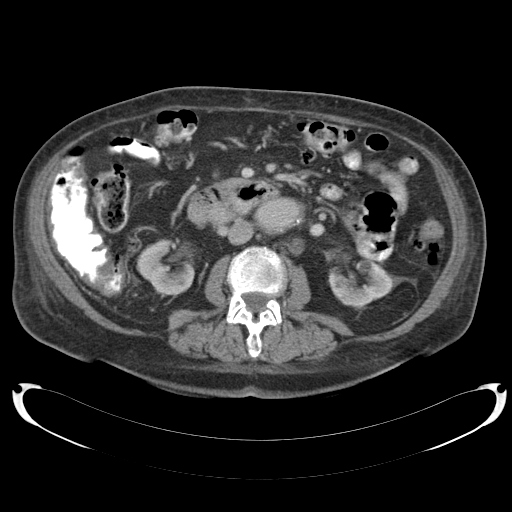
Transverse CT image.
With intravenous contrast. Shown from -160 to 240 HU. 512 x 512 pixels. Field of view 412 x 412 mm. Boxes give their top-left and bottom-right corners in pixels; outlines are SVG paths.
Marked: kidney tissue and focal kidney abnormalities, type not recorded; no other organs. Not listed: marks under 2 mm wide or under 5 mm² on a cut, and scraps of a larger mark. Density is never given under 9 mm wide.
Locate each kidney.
Right kidney tissue: outline M159 241L169 242L168 250L160 259L162 265L168 271L175 270L178 268L177 266L183 262L189 263L193 268L194 277L191 287L179 296H165L159 293L155 290L152 284L138 271L137 263L139 256L147 248Z. Left kidney tissue: outline M371 262L382 267L386 274L390 277V280H392L393 286L388 295L382 298L375 299L374 301L364 307L348 306L347 304H344L341 301H339L334 295L331 287L329 286V273L335 272L338 275L341 274L347 278L354 286L362 287L364 285H367L369 282L370 277L366 274L371 269Z.
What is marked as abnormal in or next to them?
Right renal focal abnormality, at x1=180 y1=282 x2=185 y2=287; under 5 mm on this cut.
7 x 4 mm focal abnormality of the left kidney, anteromedial part, at x1=329 y1=266 x2=340 y2=276.
8 x 5 mm focal abnormality of the left kidney, medial part, at x1=335 y1=278 x2=345 y2=289.
Focal abnormality of the left kidney, anterior part, 12 x 10 mm, at x1=358 y1=259 x2=372 y2=275; attenuation near 5 HU, near water density, darker than the nearby kidney tissue (about 95 HU).